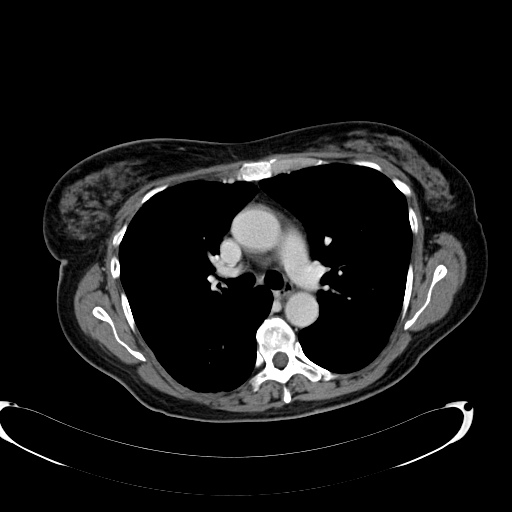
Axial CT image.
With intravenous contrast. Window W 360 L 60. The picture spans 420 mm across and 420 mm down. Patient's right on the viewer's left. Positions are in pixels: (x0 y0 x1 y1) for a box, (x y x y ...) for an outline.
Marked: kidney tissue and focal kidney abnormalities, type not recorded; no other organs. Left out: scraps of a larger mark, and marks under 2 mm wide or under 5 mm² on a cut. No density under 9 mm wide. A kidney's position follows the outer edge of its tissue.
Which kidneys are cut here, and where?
The slice lies above the level of the kidneys, by roughly 15 cm; no kidney tissue is cut.
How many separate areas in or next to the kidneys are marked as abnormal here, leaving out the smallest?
None.